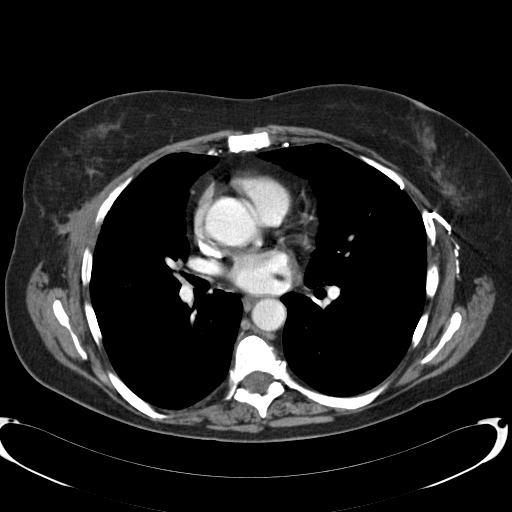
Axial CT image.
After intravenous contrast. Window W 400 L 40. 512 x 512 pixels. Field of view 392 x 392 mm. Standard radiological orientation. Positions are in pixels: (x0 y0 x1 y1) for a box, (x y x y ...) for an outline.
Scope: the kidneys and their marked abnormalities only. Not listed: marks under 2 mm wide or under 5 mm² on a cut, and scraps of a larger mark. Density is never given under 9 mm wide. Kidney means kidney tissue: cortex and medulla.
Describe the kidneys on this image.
The slice lies above the level of the kidneys, by roughly 15 cm; no kidney tissue is cut.